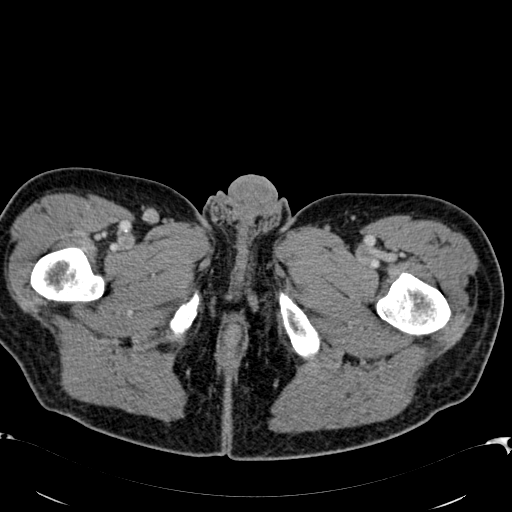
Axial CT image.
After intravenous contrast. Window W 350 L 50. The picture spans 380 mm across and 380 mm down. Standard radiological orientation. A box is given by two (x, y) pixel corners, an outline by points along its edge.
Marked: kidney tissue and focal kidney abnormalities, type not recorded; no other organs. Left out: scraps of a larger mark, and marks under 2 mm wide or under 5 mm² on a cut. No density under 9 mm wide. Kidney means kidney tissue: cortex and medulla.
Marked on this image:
The slice lies below the level of the kidneys, by about 17 cm; no kidney tissue is cut.